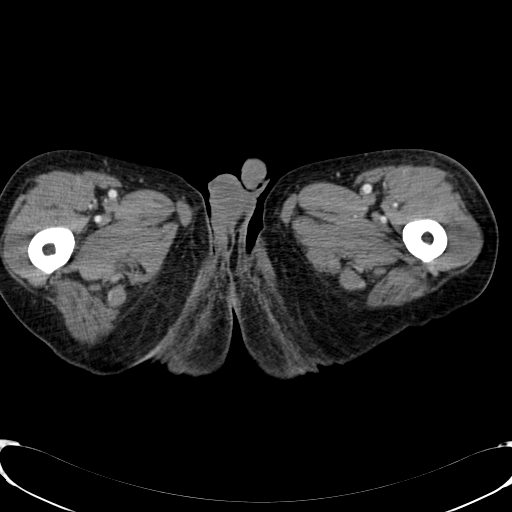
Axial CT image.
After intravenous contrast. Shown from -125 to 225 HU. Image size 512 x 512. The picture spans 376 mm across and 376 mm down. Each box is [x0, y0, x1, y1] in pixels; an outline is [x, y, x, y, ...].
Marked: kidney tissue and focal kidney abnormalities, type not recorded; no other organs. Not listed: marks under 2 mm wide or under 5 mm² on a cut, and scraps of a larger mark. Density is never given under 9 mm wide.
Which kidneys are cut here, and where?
The slice lies below the level of the kidneys, by about 25 cm; no kidney tissue is cut.
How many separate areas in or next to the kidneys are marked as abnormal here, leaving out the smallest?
None.